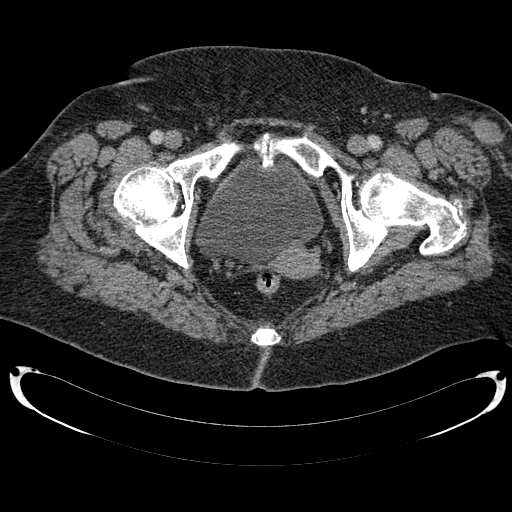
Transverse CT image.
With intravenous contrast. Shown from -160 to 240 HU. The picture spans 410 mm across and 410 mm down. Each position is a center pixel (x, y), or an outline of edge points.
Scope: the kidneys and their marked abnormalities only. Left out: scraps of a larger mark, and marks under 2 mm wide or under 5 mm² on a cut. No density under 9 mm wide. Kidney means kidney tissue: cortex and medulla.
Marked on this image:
No kidney is on this slice, which lies about 16 cm below the level of the kidney.